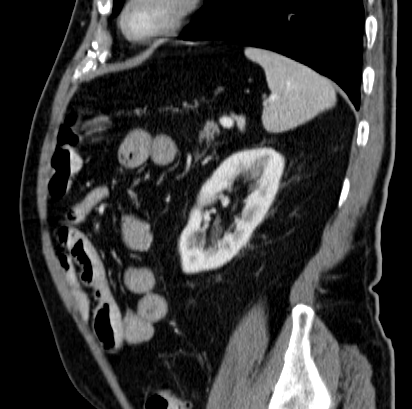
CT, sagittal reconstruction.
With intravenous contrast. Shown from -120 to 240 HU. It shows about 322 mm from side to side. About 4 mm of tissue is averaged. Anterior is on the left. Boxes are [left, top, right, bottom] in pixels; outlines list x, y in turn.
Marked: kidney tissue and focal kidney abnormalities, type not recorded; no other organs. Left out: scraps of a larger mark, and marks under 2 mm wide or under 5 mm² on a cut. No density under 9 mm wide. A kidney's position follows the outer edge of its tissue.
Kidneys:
Left kidney tissue: outline [253, 148, 273, 148, 281, 154, 284, 159, 280, 185, 277, 194, 274, 197, 273, 203, 266, 216, 256, 228, 252, 236, 242, 249, 225, 265, 222, 265, 216, 269, 205, 270, 202, 272, 184, 272, 178, 249, 179, 240, 189, 220, 191, 211, 196, 204, 199, 193, 204, 183, 227, 157, 241, 150, 250, 150].